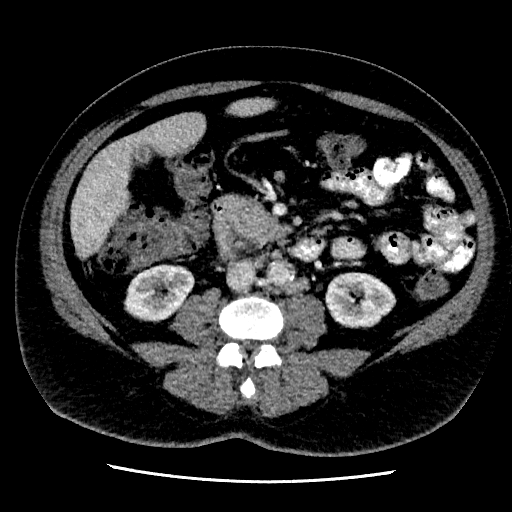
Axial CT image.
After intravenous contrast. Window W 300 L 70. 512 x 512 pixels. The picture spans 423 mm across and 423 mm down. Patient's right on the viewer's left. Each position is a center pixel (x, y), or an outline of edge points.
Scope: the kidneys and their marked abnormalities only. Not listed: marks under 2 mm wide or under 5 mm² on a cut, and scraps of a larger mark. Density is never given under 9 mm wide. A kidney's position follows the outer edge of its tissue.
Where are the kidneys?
Right kidney tissue: outline (161, 265) (179, 266) (185, 268) (192, 274) (195, 280) (194, 285) (190, 293) (185, 298) (183, 304) (177, 311) (170, 316) (162, 320) (142, 320) (132, 315) (126, 308) (126, 298) (128, 294) (129, 285) (138, 274). Left kidney tissue: outline (347, 273) (367, 273) (368, 275) (378, 278) (383, 283) (385, 283) (395, 294) (397, 299) (395, 307) (389, 315) (383, 317) (382, 320) (374, 327) (345, 327) (334, 320) (332, 314) (328, 309) (326, 295) (329, 284) (335, 277) (345, 275), at the level of its lower third.
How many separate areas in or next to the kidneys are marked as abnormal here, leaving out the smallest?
None.
No focal lesion is recorded in either kidney on this cut.